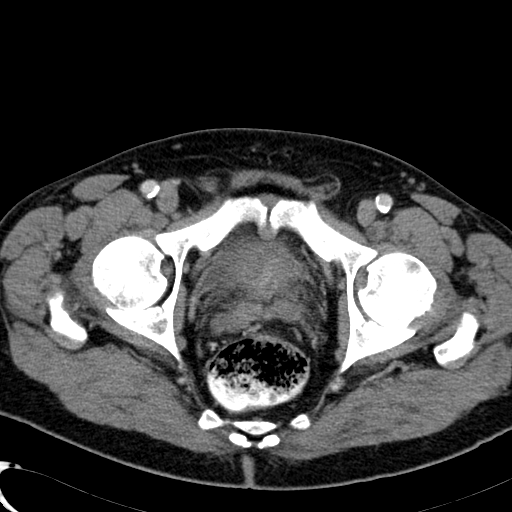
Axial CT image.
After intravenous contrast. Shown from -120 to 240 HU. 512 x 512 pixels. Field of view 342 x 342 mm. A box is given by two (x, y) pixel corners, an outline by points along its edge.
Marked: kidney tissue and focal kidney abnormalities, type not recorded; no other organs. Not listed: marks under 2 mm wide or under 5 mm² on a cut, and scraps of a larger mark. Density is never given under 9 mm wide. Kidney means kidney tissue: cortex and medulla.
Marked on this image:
The slice lies below the level of the kidneys, by about 15 cm; no kidney tissue is cut.